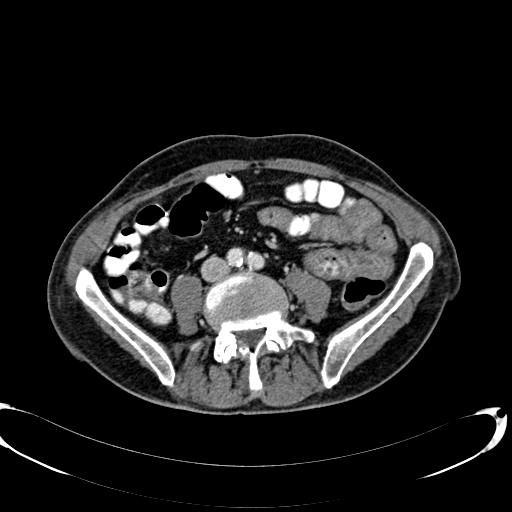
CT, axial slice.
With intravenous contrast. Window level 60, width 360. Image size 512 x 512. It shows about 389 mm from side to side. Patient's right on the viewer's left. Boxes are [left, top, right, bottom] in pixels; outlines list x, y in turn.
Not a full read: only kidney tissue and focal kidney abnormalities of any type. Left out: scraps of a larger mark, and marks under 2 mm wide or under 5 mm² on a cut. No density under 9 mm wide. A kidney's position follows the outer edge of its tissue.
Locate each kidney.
No kidney is on this slice, which lies roughly 3 cm below the level of the kidney.
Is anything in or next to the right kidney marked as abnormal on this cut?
No.
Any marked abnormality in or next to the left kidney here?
No.